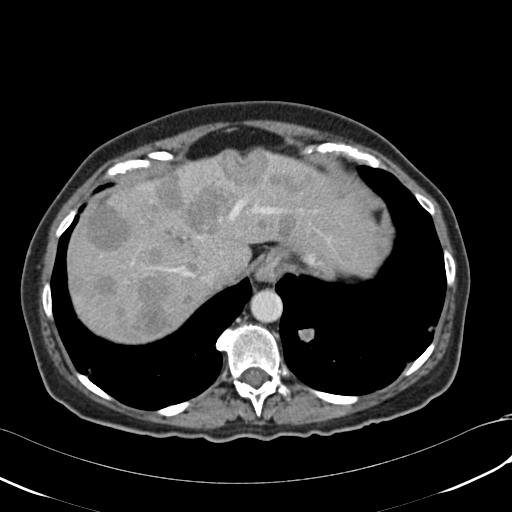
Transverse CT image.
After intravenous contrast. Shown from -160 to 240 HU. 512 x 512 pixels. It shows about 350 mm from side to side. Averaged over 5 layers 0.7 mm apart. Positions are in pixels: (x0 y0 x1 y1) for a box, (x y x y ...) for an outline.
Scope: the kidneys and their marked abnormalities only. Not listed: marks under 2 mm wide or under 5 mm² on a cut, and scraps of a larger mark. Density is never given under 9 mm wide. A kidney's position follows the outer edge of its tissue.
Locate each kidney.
No kidney is on this slice, which lies about 4 cm above the level of the kidneys.
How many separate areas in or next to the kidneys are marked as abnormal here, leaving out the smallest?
None.